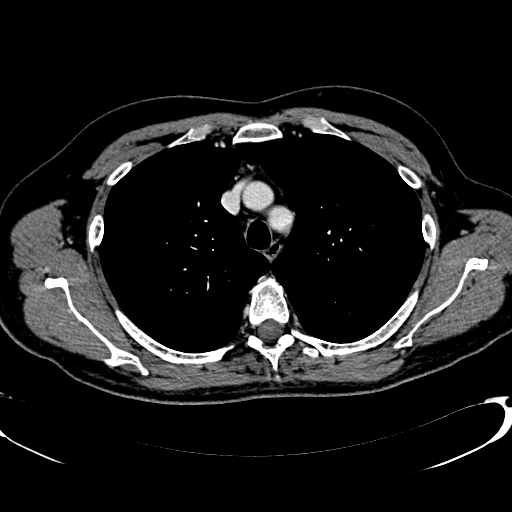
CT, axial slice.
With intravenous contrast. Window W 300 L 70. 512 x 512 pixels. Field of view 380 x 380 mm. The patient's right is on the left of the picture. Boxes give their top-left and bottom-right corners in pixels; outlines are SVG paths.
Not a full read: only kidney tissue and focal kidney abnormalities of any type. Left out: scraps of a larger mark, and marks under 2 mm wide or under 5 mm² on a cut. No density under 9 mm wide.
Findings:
No kidney is on this slice, which lies about 18 cm above the level of the kidneys.